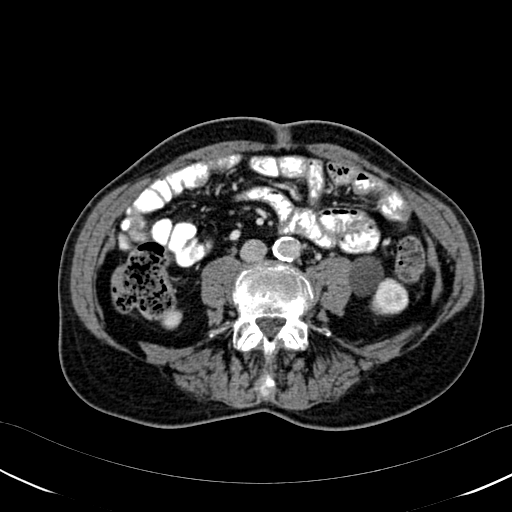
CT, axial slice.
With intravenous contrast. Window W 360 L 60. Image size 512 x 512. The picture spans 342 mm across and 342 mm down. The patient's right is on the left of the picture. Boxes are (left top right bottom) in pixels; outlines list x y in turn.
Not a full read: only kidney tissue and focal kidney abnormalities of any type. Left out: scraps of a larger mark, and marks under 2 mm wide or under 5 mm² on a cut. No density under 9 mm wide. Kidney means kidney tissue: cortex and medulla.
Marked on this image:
Right kidney tissue: outline (175 307 181 308 183 310 183 319 181 320 181 323 177 328 175 329 165 328 163 326 162 321 160 320 161 316 165 312 171 310), cut through its lower pole. Left kidney tissue: outline (383 277 391 279 399 285 401 283 401 286 403 286 405 290 406 289 409 298 408 306 399 315 395 317 382 317 375 315 372 312 372 304 367 298 373 293), at the level of its lower pole.
Focal lesion of the left kidney, anteromedial part, 28 by 23 mm, at (348 255 385 299); mean about 5 HU, near water density.
No focal abnormality is marked in the right kidney on this image.